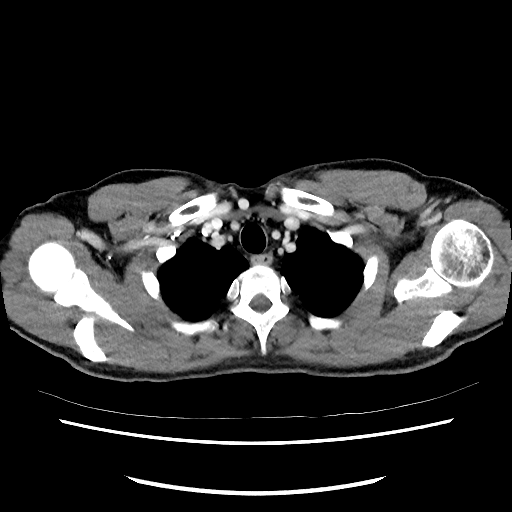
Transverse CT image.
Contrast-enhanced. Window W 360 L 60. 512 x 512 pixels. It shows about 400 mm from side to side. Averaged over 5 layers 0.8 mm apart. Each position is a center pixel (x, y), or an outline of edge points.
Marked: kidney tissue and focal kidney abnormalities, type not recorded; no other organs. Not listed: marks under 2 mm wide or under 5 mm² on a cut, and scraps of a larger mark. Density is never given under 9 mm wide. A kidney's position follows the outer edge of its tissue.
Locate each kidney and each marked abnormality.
No kidney is on this slice, which lies roughly 27 cm above the level of the kidneys.